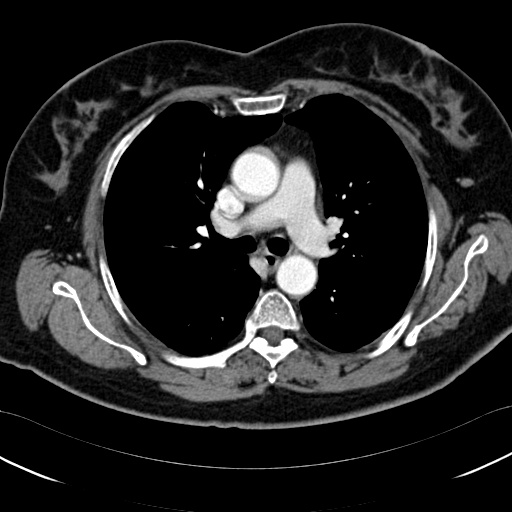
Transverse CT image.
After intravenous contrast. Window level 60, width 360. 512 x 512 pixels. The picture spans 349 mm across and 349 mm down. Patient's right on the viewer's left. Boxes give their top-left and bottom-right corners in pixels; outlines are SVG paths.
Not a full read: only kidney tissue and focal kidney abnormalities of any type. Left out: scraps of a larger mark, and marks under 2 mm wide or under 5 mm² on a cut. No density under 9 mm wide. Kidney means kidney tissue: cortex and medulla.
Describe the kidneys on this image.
This slice is about 13 cm above the level of the kidneys and shows no kidney.